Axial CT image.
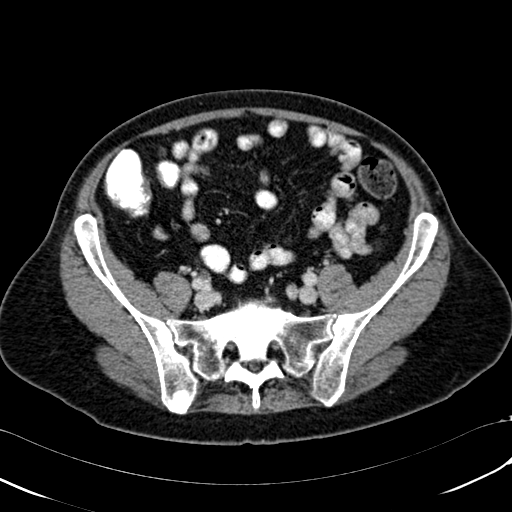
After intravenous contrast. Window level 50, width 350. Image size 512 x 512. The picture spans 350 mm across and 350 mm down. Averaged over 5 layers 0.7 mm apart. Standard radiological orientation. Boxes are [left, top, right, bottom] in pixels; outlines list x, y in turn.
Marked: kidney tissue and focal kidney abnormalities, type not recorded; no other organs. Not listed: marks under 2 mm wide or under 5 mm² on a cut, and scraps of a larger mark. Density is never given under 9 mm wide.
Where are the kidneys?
The slice lies below the level of the kidneys, by about 6 cm; no kidney tissue is cut.
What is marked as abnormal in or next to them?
None.